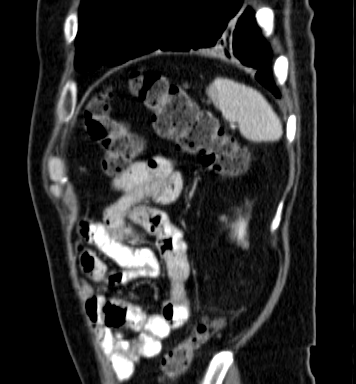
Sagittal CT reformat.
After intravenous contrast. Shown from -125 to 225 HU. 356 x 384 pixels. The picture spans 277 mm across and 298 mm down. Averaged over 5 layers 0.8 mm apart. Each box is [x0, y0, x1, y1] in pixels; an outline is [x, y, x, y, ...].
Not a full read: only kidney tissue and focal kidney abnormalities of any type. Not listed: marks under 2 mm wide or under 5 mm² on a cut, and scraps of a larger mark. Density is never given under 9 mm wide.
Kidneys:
The left renal parenchyma is at [233, 219, 248, 237].
1.1 x 1.0 cm abnormality of the left kidney, at [236, 234, 250, 250]; average density 55 HU, lower than the kidney tissue beside it (about 115 HU).